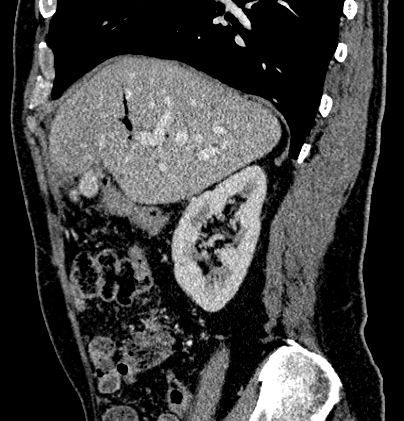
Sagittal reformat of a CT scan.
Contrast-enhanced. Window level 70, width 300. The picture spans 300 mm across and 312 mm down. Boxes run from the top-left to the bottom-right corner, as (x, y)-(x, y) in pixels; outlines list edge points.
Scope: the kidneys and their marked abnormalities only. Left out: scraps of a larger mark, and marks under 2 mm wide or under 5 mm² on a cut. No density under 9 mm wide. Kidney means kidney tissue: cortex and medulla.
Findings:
Right kidney tissue: (169, 164)-(268, 314).